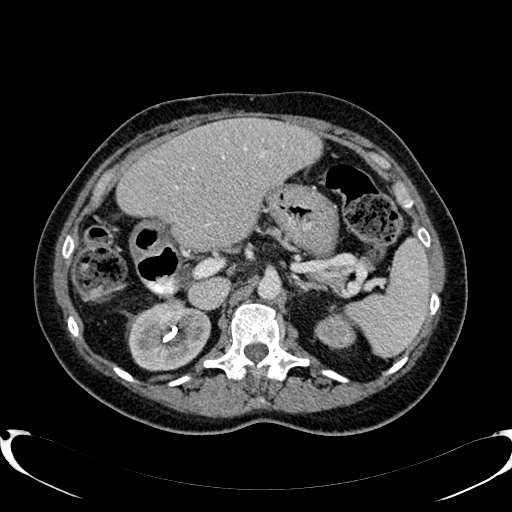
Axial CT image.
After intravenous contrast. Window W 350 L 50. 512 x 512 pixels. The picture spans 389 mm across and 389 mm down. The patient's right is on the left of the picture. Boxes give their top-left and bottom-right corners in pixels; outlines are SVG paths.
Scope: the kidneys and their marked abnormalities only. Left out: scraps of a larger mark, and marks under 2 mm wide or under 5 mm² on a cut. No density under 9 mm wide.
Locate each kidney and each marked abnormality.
The right renal parenchyma is at x1=126 y1=302 x2=213 y2=373. Left kidney tissue: x1=316 y1=315 x2=355 y2=349; the slice crosses its upper third.
No focal abnormality is marked in either kidney on this image.